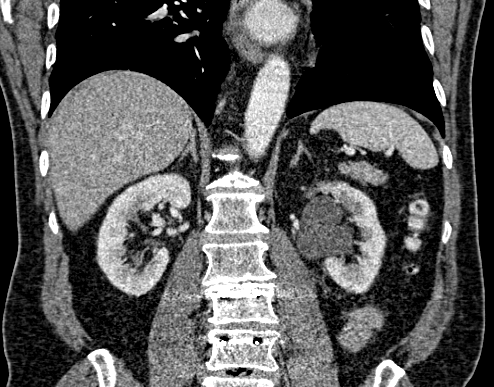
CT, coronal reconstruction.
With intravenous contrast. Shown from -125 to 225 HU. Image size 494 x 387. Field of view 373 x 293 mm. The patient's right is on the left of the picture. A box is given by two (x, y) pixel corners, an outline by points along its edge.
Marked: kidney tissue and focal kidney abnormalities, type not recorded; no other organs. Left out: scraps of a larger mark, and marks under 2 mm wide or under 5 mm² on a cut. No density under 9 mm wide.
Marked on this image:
The right renal parenchyma is at (94, 171)-(193, 298). Left kidney (319, 179)-(388, 297).
No focal abnormality is marked in either kidney on this image.